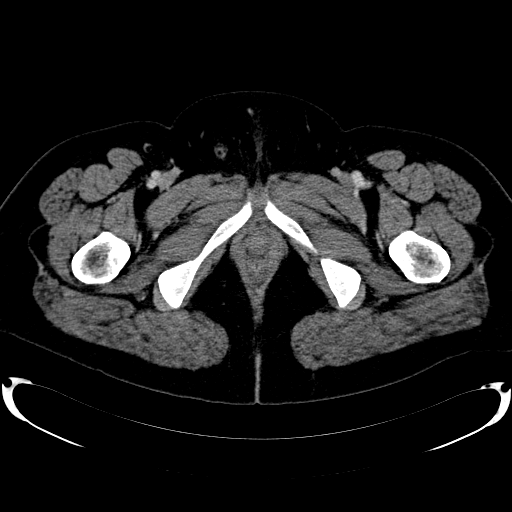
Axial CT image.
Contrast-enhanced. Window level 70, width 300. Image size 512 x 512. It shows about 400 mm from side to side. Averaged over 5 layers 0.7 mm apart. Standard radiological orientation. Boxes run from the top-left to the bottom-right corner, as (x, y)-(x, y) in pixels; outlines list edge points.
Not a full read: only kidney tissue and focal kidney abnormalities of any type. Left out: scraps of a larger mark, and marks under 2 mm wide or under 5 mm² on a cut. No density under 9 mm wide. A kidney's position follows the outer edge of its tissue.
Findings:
This slice is roughly 24 cm below the level of the kidneys and shows no kidney.